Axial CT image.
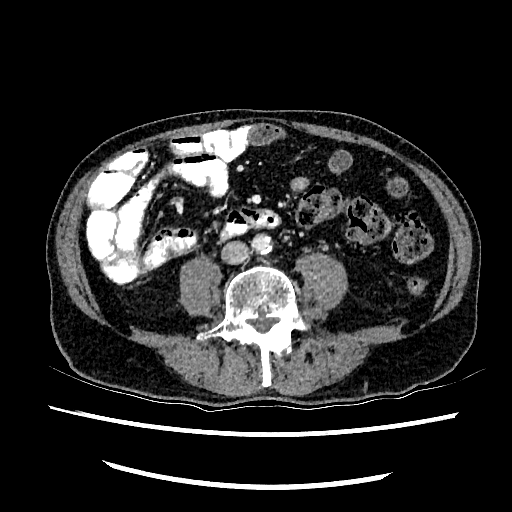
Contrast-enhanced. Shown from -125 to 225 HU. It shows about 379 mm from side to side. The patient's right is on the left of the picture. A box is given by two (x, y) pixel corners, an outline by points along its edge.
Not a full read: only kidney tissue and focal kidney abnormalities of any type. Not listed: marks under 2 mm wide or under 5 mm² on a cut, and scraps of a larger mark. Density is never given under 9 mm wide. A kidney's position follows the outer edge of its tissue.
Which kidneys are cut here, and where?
This slice is less than 3 cm below the level of the kidneys and shows no kidney.
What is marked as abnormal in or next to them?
None.